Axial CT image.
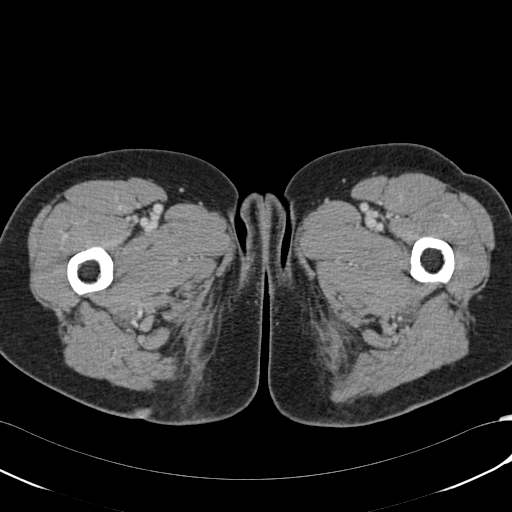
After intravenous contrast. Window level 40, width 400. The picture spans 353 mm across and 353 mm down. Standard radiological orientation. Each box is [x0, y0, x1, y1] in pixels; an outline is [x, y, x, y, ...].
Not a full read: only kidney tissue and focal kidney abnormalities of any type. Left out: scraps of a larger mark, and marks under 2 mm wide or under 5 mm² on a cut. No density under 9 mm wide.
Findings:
The slice lies below the level of the kidneys, by roughly 24 cm; no kidney tissue is cut.